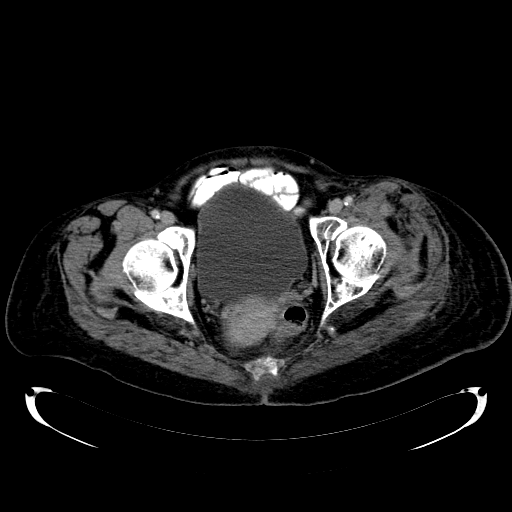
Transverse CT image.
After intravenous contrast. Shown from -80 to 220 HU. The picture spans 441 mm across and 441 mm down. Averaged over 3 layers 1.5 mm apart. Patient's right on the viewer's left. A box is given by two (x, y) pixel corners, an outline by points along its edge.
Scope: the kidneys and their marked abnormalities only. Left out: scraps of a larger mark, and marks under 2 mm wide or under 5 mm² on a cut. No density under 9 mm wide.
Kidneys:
No kidney is on this slice, which lies about 11 cm below the level of the kidneys.